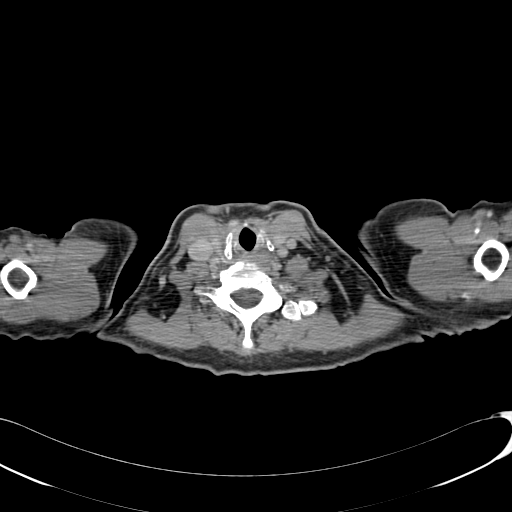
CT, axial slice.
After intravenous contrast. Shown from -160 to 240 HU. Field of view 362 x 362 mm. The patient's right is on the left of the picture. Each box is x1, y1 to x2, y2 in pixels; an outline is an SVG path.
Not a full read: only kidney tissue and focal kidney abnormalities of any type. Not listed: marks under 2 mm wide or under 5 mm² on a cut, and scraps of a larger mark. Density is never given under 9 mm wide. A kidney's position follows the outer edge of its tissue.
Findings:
No kidney is on this slice, which lies roughly 23 cm above the level of the kidneys.